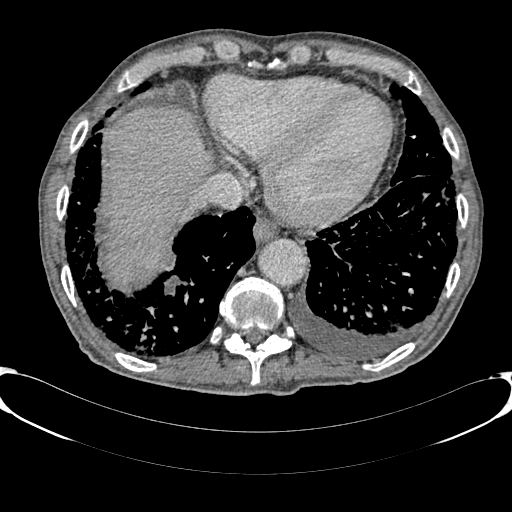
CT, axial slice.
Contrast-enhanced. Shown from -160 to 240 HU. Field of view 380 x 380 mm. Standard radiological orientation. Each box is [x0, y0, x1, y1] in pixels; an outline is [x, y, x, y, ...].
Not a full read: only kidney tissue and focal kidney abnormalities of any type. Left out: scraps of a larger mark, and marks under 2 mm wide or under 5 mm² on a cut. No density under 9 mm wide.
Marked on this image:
The slice lies above the level of the kidneys, by roughly 4 cm; no kidney tissue is cut.